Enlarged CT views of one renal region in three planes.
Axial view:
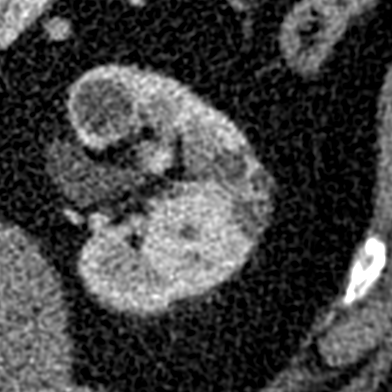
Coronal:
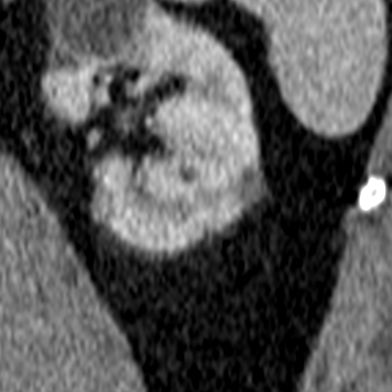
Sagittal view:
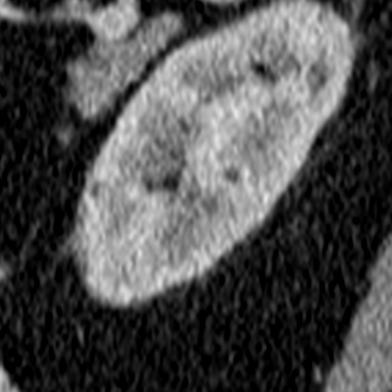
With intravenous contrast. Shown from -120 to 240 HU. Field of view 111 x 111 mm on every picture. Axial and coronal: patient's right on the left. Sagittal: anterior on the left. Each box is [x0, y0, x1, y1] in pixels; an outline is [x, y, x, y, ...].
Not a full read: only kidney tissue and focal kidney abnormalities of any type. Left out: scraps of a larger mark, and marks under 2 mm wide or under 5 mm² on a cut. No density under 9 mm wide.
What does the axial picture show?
Left kidney tissue: outline [111, 64, 118, 67, 129, 67, 134, 72, 156, 75, 173, 81, 189, 89, 211, 108, 216, 108, 223, 118, 244, 136, 245, 142, 256, 160, 258, 171, 252, 174, 248, 181, 251, 187, 257, 191, 272, 191, 272, 207, 267, 208, 259, 196, 244, 196, 234, 203, 228, 214, 228, 221, 247, 240, 256, 241, 247, 264, 222, 286, 203, 292, 195, 297, 178, 300, 164, 311, 127, 311, 114, 306, 92, 292, 77, 272, 77, 257, 96, 238, 99, 232, 125, 232, 124, 235, 129, 240, 138, 240, 147, 234, 157, 216, 181, 192, 190, 173, 187, 162, 184, 159, 184, 151, 180, 147, 168, 143, 163, 138, 149, 138, 139, 133, 126, 133, 125, 130, 132, 120, 134, 112, 129, 88, 114, 75, 101, 75, 97, 78, 86, 76, 94, 67, 107, 67]; the slice crosses its middle third.
The left kidney has a focal abnormality of 19 x 18 mm, anteromedial part, at [70, 73, 136, 140]; mean about 10 HU, hypodense to the adjacent parenchyma (95 HU). 7 x 6 mm focal abnormality of the left kidney, posterolateral part, at [174, 221, 203, 245]. Focal abnormality of the left kidney, 12 x 10 mm, at [202, 145, 249, 184]; about 25 HU inside, darker than the nearby kidney tissue (about 95 HU). Focal abnormality of the left kidney, at [226, 194, 271, 242]; seen only at its margin on this cut. The left kidney has a focal abnormality of 8 x 7 mm, at [246, 166, 277, 192].
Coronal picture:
Left kidney tissue: outline [148, 0, 164, 2, 171, 12, 180, 14, 198, 28, 206, 31, 221, 45, 235, 63, 250, 98, 250, 110, 256, 123, 258, 150, 263, 167, 260, 170, 254, 166, 246, 167, 228, 184, 226, 189, 236, 195, 240, 208, 236, 219, 232, 223, 224, 226, 200, 243, 189, 247, 183, 253, 167, 257, 149, 256, 122, 243, 114, 235, 97, 212, 100, 202, 97, 182, 100, 172, 111, 161, 121, 162, 124, 173, 128, 176, 142, 176, 150, 170, 160, 153, 163, 142, 159, 124, 160, 105, 164, 99, 176, 94, 176, 85, 161, 76, 138, 76, 123, 70, 119, 66, 108, 66, 98, 79, 90, 116, 81, 123, 68, 123, 58, 118, 50, 111, 45, 101, 53, 58, 53, 46, 56, 42, 60, 42, 71, 54, 84, 59, 122, 49, 143, 30, 143, 25, 148, 16] (cut off by the picture's edge).
Focal abnormality of the left kidney, at [38, 0, 151, 61]; partly outside the picture. Focal abnormality of the left kidney, at [101, 187, 116, 207]; smaller than 5 mm in this plane. Focal abnormality of the left kidney, 6 x 6 mm, at [175, 163, 202, 187]. Left renal focal abnormality, outline [247, 166, 255, 166, 258, 168, 261, 173, 262, 180, 266, 190, 264, 196, 249, 211, 245, 212, 242, 211, 239, 207, 235, 195, 225, 190, 227, 184, 242, 169]; seen only at its margin on this cut.
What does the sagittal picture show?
Left kidney tissue: [73, 0, 354, 312].
Focal abnormality of the left kidney, posterior middle third, 7 x 4 mm, at [222, 164, 244, 188].
Axial [174, 221, 203, 245], coronal [175, 163, 202, 187] and sagittal [222, 164, 244, 188] show the same focal abnormality: left kidney, middle third, 7 mm wide, 6 mm deep and 6 mm tall on these cuts.